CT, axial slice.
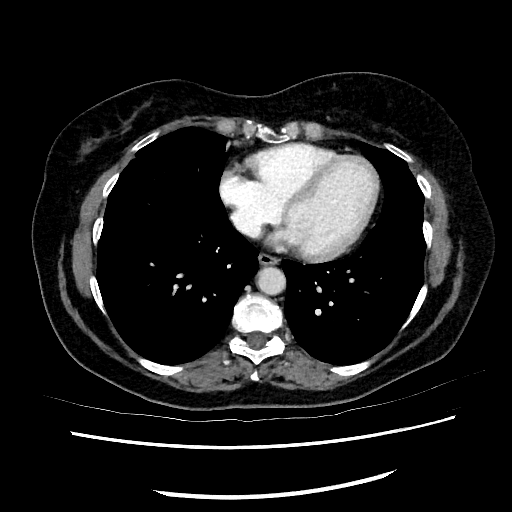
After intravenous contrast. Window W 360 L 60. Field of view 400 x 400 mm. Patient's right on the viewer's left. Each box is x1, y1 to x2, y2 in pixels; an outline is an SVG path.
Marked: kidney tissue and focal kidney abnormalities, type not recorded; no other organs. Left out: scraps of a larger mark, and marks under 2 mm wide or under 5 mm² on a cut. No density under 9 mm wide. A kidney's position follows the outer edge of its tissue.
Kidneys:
No kidney is on this slice, which lies roughly 7 cm above the level of the kidneys.